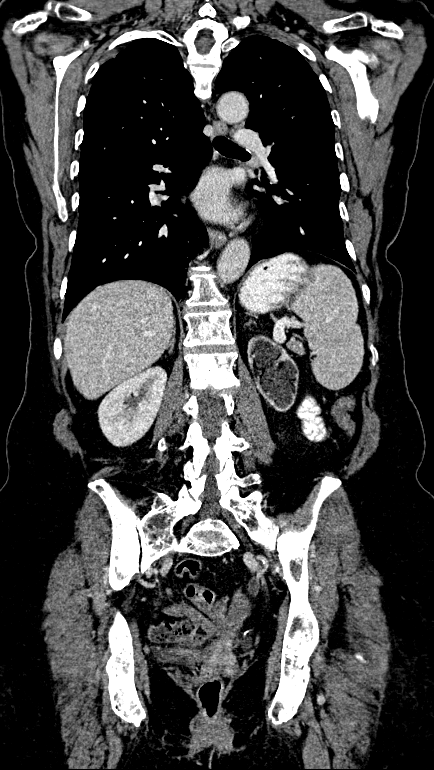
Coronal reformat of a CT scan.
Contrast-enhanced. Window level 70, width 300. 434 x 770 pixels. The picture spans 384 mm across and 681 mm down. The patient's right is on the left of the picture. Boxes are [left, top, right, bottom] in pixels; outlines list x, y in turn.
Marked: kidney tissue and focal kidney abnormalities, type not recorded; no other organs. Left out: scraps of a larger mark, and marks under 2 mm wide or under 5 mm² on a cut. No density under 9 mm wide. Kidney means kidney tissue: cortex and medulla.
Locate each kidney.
Right kidney tissue: outline [155, 366, 162, 367, 167, 375, 167, 381, 162, 397, 162, 402, 160, 404, 154, 421, 147, 432, 136, 442, 126, 446, 115, 446, 108, 440, 102, 430, 98, 417, 99, 406, 104, 398, 121, 383, 132, 377, 135, 377, 141, 372, 146, 371, 150, 367]. Left kidney tissue: outline [255, 337, 264, 337, 279, 344, 284, 348, 297, 364, 299, 370, 297, 396, 296, 399, 293, 402, 293, 405, 284, 413, 280, 413, 264, 399, 258, 389, 258, 385, 260, 385, 263, 392, 271, 399, 274, 400, 280, 407, 284, 407, 290, 402, 291, 396, 294, 390, 292, 383, 295, 379, 295, 368, 289, 363, 283, 362, 281, 360, 278, 350, 267, 340, 256, 340, 253, 345, 253, 364, 255, 367, 255, 372, 257, 376, 253, 374, 253, 372, 248, 363, 247, 346, 250, 340].
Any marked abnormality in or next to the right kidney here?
No. The right kidney shows no marked focal lesion here.
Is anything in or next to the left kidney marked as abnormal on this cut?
No. No focal lesion is recorded in the left kidney on this cut.